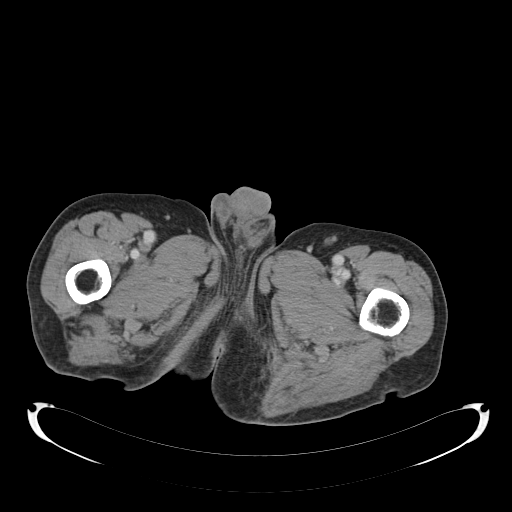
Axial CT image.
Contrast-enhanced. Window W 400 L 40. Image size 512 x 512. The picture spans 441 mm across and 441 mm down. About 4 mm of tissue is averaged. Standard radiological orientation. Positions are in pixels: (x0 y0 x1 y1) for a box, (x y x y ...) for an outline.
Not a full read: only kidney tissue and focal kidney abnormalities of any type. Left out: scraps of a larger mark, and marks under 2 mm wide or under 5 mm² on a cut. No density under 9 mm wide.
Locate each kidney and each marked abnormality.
The slice lies below the level of the kidneys, by about 22 cm; no kidney tissue is cut.